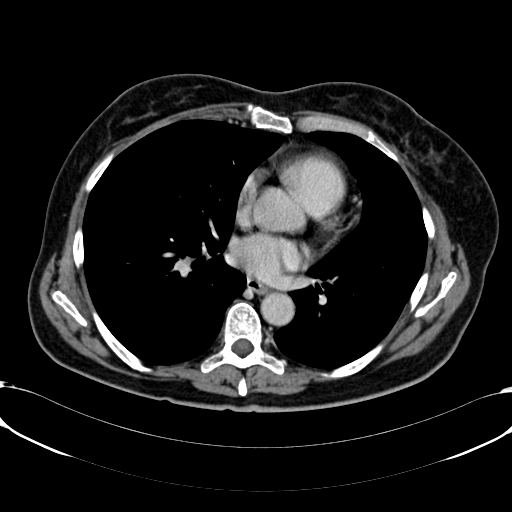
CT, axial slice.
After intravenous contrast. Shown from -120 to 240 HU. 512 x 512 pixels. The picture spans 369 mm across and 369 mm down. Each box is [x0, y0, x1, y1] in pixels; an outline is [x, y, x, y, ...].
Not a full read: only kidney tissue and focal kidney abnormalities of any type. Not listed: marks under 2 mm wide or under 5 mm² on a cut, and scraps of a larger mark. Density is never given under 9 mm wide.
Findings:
The slice lies above the level of the kidneys, by roughly 11 cm; no kidney tissue is cut.